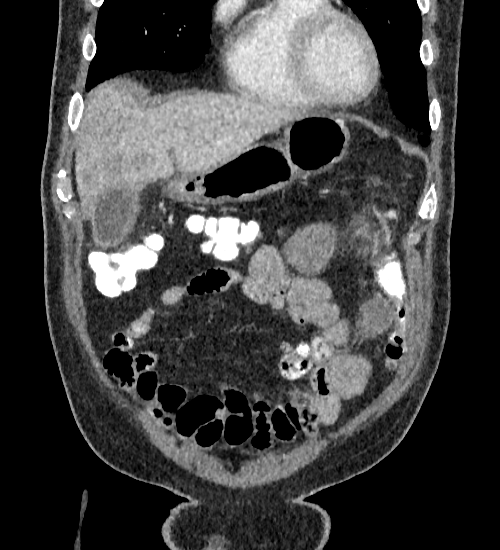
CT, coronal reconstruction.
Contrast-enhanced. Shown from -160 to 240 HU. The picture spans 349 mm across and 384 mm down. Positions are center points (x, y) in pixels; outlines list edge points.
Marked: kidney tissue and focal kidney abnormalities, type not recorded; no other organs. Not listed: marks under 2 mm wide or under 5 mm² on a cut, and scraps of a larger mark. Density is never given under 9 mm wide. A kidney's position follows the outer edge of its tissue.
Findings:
No right kidney on this image. On the left, this cut meets only the lesion; it joins the kidney tissue on other slices.
38 mm lesion of the left kidney, at center (310, 249); mean about 55 HU. 29 mm lesion of the left kidney, at center (379, 315); about 40 HU inside.
Impression: two separate marked areas on this image, the largest 38 mm on the left.